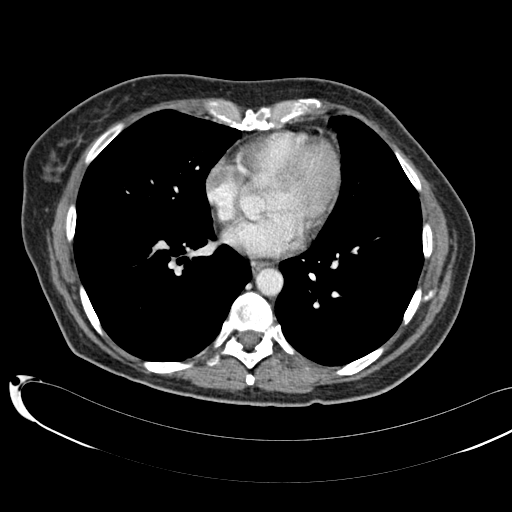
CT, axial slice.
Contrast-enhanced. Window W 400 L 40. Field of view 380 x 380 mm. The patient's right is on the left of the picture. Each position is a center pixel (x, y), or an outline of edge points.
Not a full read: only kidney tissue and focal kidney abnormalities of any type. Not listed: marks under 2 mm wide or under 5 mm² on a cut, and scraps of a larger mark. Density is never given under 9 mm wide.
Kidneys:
The slice lies above the level of the kidneys, by about 9 cm; no kidney tissue is cut.